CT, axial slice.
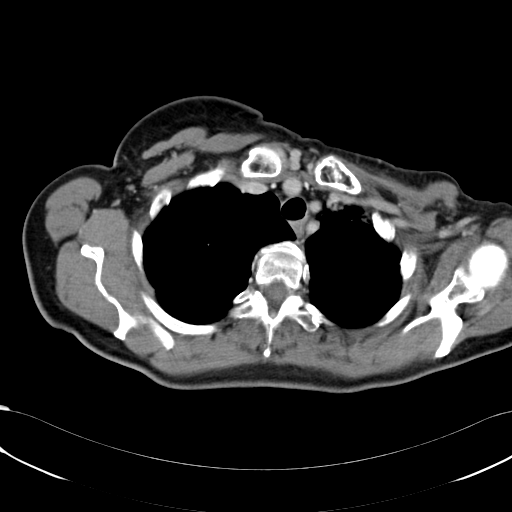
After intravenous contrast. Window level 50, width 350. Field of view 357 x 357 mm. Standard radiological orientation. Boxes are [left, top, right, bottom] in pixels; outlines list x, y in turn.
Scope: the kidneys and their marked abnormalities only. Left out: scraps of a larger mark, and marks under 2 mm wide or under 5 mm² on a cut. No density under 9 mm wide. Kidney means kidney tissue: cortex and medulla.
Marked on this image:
This slice is about 25 cm above the level of the kidneys and shows no kidney.